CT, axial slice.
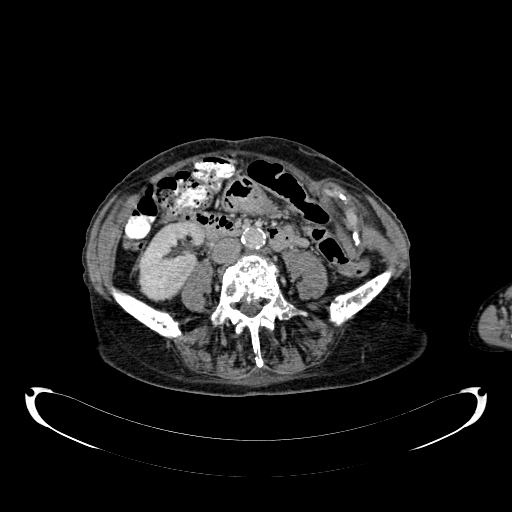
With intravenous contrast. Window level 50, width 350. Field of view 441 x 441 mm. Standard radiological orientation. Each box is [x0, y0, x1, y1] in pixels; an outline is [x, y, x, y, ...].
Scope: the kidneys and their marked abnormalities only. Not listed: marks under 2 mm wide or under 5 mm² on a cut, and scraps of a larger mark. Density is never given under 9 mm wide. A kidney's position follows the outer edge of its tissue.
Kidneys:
Right kidney [138, 220, 206, 303]. The left kidney is not seen on this cut.
No focal abnormality is recorded in the right kidney on this cut.